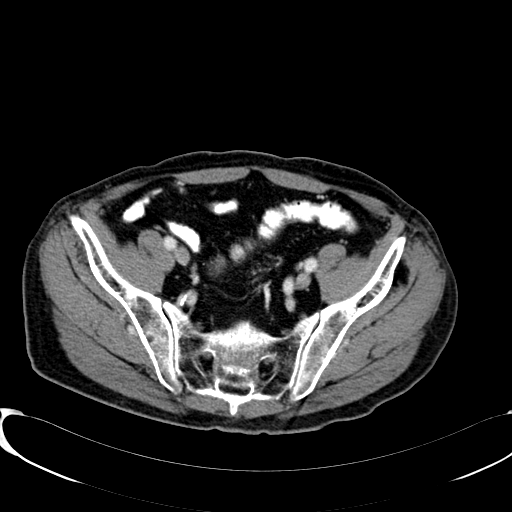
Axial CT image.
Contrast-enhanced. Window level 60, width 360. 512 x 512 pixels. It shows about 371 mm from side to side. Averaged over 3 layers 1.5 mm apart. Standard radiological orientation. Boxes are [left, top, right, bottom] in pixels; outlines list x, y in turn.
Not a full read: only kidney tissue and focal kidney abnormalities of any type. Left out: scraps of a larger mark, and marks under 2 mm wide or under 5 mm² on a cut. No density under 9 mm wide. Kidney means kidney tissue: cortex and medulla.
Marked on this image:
The slice lies below the level of the kidneys, by roughly 12 cm; no kidney tissue is cut.